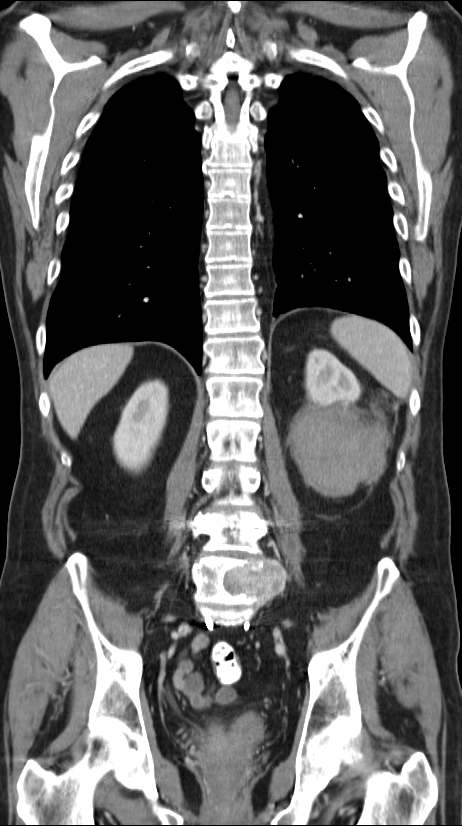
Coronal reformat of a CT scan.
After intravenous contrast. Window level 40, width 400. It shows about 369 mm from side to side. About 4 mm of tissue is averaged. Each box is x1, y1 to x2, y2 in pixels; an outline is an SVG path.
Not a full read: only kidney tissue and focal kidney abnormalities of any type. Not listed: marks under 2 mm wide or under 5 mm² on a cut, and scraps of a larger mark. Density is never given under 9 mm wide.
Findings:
Right kidney tissue: outline M158 380L165 386L167 390V400L169 402L164 428L162 430L159 441L151 452V457L147 463L139 470H130L129 468L123 466L118 460L113 446V440L121 420L123 409L136 390L146 382Z. Left kidney tissue: in two parts, outline M316 348L329 351L353 372L360 386V395L357 401L360 407L352 406V402L350 400H340L334 404L328 405H315L312 402L306 391V363L308 355L311 351Z and outline M375 396H392L396 400L397 404L394 406H374L372 405V400Z.
Focal abnormality of the left kidney, 91 mm, outline M338 400H352V405L363 408L365 410H369L372 408V406H392L391 411H387L384 413L386 414L388 432V439L386 441L387 443L384 446L385 466L383 474L376 479L373 482V484H364L361 482L356 485L354 489L347 495L326 496L319 492L304 479L299 465L294 462V457L292 456L294 454L292 452L293 437L291 429L303 410L308 406L332 404Z. 12 mm focal abnormality of the left kidney, at x1=374 y1=390 x2=391 y2=397.
No focal abnormality is recorded in the right kidney on this cut.
Impression: two separate marked areas on this image; the largest, on the left, measures 91 mm.